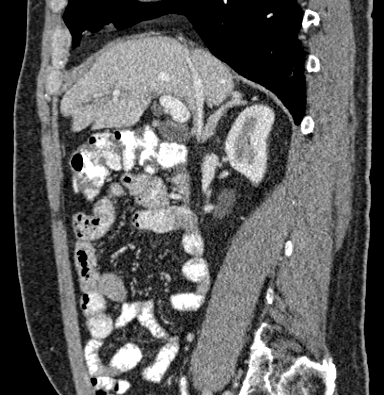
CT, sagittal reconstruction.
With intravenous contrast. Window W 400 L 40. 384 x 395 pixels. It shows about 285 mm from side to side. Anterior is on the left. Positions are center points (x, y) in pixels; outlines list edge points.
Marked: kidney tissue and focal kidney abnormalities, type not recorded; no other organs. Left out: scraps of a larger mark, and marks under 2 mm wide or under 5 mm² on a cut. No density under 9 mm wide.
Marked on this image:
Right kidney tissue: outline (252, 105) (265, 106) (274, 113) (269, 136) (266, 141) (266, 170) (261, 178) (256, 181) (249, 179) (240, 173) (231, 165) (225, 149) (225, 142) (230, 133) (230, 130) (233, 128) (234, 123) (242, 112).
The right kidney shows no marked focal lesion here.